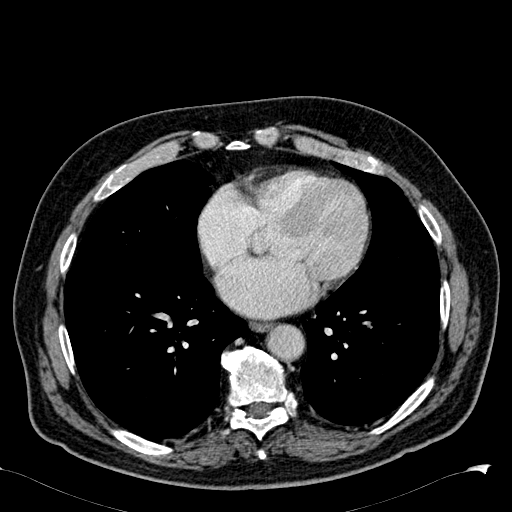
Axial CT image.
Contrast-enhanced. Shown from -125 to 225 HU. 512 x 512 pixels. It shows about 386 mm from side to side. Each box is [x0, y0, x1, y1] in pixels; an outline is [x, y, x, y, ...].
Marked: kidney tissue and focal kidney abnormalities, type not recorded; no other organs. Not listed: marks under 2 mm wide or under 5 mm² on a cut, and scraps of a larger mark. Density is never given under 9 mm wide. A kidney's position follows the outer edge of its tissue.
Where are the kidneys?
This slice is about 12 cm above the level of the kidney and shows no kidney.
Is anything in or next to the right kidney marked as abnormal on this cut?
No.
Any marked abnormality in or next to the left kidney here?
No.